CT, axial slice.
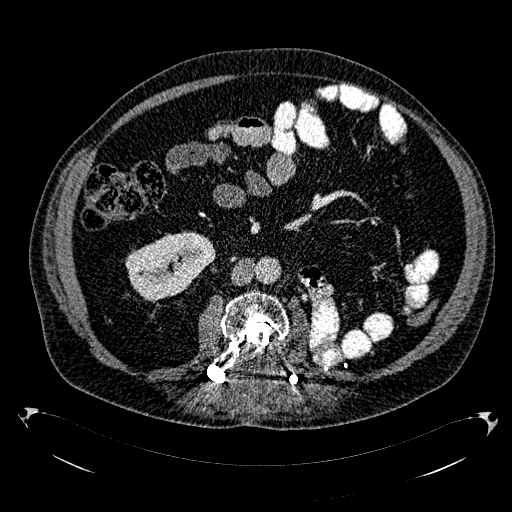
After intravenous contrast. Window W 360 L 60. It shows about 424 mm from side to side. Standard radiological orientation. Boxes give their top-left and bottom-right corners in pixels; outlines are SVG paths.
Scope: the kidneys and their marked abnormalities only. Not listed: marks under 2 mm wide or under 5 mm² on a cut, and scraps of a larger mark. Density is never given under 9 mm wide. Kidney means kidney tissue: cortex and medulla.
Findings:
The right renal parenchyma is at x1=126 y1=231 x2=217 y2=302, cut through its lower pole. The left renal fossa holds no kidney.
Lesion of the right kidney, at x1=138 y1=270 x2=145 y2=277; smaller than 5 mm in this plane.